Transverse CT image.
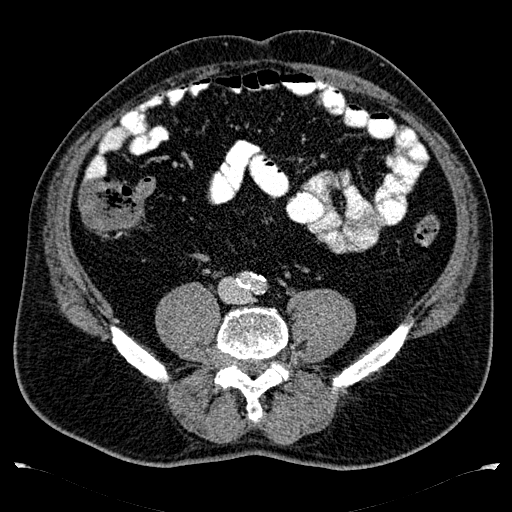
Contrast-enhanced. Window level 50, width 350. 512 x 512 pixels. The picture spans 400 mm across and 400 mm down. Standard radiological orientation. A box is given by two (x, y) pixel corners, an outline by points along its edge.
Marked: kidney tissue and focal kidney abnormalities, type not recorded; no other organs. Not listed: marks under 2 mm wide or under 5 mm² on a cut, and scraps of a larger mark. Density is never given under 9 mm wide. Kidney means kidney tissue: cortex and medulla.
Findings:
The slice lies below the level of the kidneys, by roughly 3 cm; no kidney tissue is cut.